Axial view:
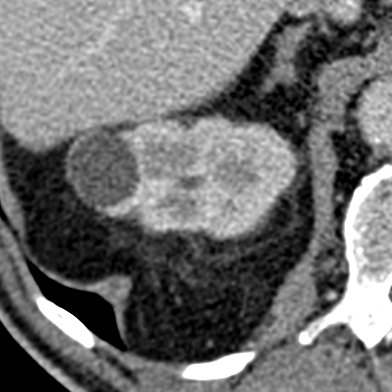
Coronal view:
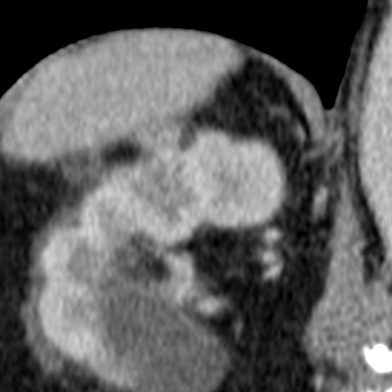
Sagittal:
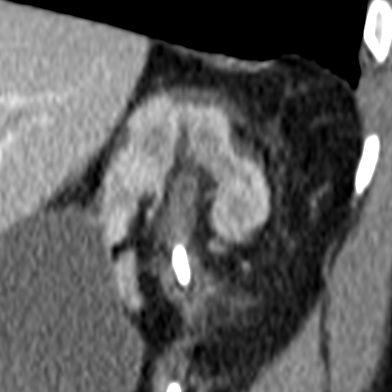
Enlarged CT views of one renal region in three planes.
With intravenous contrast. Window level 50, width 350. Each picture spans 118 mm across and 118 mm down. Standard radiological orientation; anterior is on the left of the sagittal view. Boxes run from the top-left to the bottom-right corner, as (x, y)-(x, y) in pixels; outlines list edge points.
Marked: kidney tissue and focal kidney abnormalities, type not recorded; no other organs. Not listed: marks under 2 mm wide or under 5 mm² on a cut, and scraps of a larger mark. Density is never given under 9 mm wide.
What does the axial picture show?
Right kidney tissue: outline (195, 116) (233, 116) (237, 119) (254, 122) (264, 128) (269, 128) (289, 148) (295, 160) (292, 190) (287, 195) (283, 205) (268, 222) (262, 225) (255, 225) (253, 227) (254, 230) (228, 242) (213, 239) (199, 231) (179, 231) (174, 236) (170, 234) (153, 239) (142, 231) (135, 230) (127, 222) (110, 219) (94, 211) (95, 205) (118, 205) (130, 199) (135, 194) (140, 183) (137, 152) (120, 136) (121, 131) (130, 131) (138, 128) (150, 119) (179, 119) (181, 126) (188, 131) (194, 127).
The right kidney has a focal abnormality of 24 x 22 mm, lateral part, at (67, 126)-(142, 207); about 5 HU inside, close to water in density. Right renal focal abnormality, at (179, 114)-(197, 133); smaller than 5 mm in this plane. Right renal focal abnormality, at (224, 197)-(237, 215); smaller than 5 mm in this plane.
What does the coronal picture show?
Right kidney tissue: outline (199, 131) (247, 136) (273, 148) (287, 176) (285, 184) (288, 189) (276, 213) (259, 226) (222, 227) (215, 222) (205, 220) (196, 223) (183, 235) (173, 251) (163, 256) (148, 258) (138, 265) (141, 270) (154, 280) (159, 278) (171, 279) (161, 282) (153, 289) (153, 294) (147, 294) (142, 290) (145, 284) (144, 283) (135, 284) (134, 280) (130, 277) (127, 279) (126, 284) (114, 295) (106, 297) (98, 305) (95, 310) (98, 339) (105, 350) (124, 360) (135, 388) (135, 391) (104, 391) (98, 378) (87, 375) (79, 367) (66, 367) (64, 365) (65, 359) (55, 350) (46, 334) (46, 329) (35, 301) (35, 272) (38, 254) (46, 245) (48, 239) (65, 224) (65, 219) (73, 213) (77, 203) (78, 185) (104, 179) (97, 173) (96, 158) (106, 157) (111, 161) (117, 162) (138, 161) (147, 152) (147, 150) (139, 145) (150, 133) (179, 132) (181, 134) (179, 144) (183, 147) (188, 147) (192, 144).
Focal abnormality of the right kidney, outline (32, 301) (37, 303) (47, 335) (52, 344) (66, 358) (63, 369) (58, 372) (47, 372) (31, 356) (24, 345) (25, 324) (20, 315) (20, 309); seen only at its margin on this cut. Right renal focal abnormality, at (59, 155)-(106, 184); only its edge is cut here. Focal abnormality of the right kidney, outline (129, 282) (149, 294) (161, 291) (167, 295) (188, 300) (200, 310) (212, 313) (206, 320) (225, 342) (226, 360) (211, 391) (136, 391) (122, 359) (103, 350) (97, 339) (95, 308) (104, 297) (112, 295); cut off by the picture's edge. 7 x 5 mm focal abnormality of the right kidney, at (177, 125)-(198, 149).
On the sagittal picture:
Right kidney tissue: outline (172, 87) (187, 87) (195, 92) (212, 92) (227, 103) (231, 115) (231, 144) (245, 161) (255, 162) (262, 169) (268, 187) (268, 215) (264, 221) (257, 224) (248, 237) (236, 242) (229, 241) (223, 235) (212, 215) (216, 203) (216, 185) (201, 167) (199, 159) (192, 148) (176, 147) (172, 150) (171, 168) (165, 185) (155, 192) (132, 216) (117, 238) (114, 249) (111, 252) (107, 249) (106, 234) (100, 228) (93, 225) (91, 215) (101, 204) (99, 193) (113, 149) (117, 146) (126, 146) (128, 144) (130, 140) (128, 123) (144, 97) (150, 92) (163, 92).
Focal abnormality of the right kidney, outline (91, 202) (101, 203) (99, 210) (92, 215) (91, 219) (96, 226) (107, 233) (107, 248) (110, 253) (111, 268) (117, 293) (130, 307) (128, 318) (133, 323) (136, 334) (136, 343) (141, 359) (133, 390) (132, 391) (0, 391) (0, 232) (5, 231) (9, 227) (16, 226) (21, 217) (34, 217) (41, 212) (55, 212) (69, 207) (83, 207); cut off by the picture's edge. Focal abnormality of the right kidney, anterior part, 6 x 5 mm, at (114, 125)-(132, 149). Focal abnormality of the right kidney, posterior part, at (230, 140)-(254, 154).
Axial (179, 114)-(197, 133), coronal (177, 125)-(198, 149) and sagittal (114, 125)-(132, 149) show the same focal abnormality: right kidney, under 5 mm on the axial cut.